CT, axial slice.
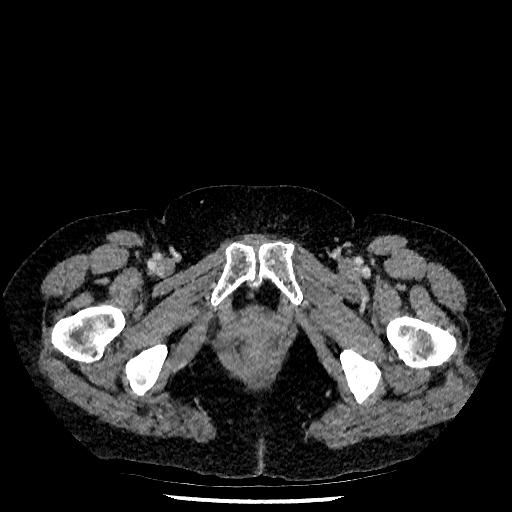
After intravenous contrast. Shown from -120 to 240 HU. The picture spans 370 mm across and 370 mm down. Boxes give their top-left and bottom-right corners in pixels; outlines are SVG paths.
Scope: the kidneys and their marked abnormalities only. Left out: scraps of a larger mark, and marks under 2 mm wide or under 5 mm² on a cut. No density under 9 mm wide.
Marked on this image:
This slice is about 18 cm below the level of the kidneys and shows no kidney.